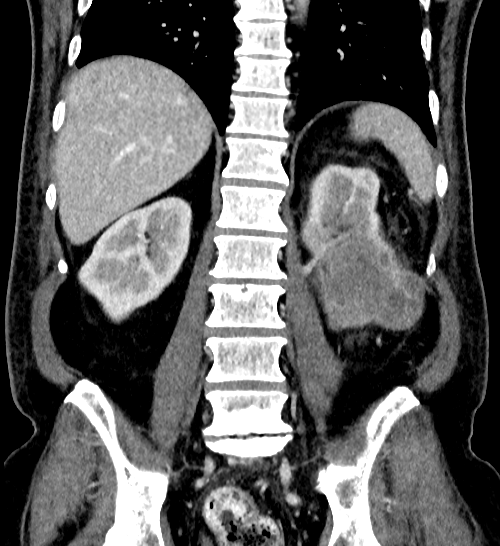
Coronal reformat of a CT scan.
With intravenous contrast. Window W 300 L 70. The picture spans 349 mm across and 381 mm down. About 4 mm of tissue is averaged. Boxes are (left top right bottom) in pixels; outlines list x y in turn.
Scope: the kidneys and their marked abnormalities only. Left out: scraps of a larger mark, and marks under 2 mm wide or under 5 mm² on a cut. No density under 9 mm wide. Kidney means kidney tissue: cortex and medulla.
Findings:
Right kidney tissue: (77 192 194 322). Left kidney tissue: outline (331 164 345 165 352 169 357 167 369 167 377 173 380 179 380 196 377 211 385 230 386 237 384 239 377 240 360 234 345 234 327 237 317 237 314 239 316 242 315 243 305 242 302 222 309 210 312 182 322 170).
| Finding and side | Description | Size on this cut | Attenuation | Position |
|---|---|---|---|---|
| lesion, left kidney | - | 9.2 x 7.1 cm | mean about 70 HU | outline (341 234 363 234 375 239 386 241 391 246 395 257 399 261 405 263 409 269 418 271 423 277 423 310 415 323 409 328 394 330 388 329 378 324 370 324 357 328 339 329 333 329 329 326 328 317 319 304 312 286 312 273 310 268 310 261 312 258 311 250 308 244 315 242 316 241 313 238 315 237 334 236) |
No lesion is recorded in the right kidney on this cut.